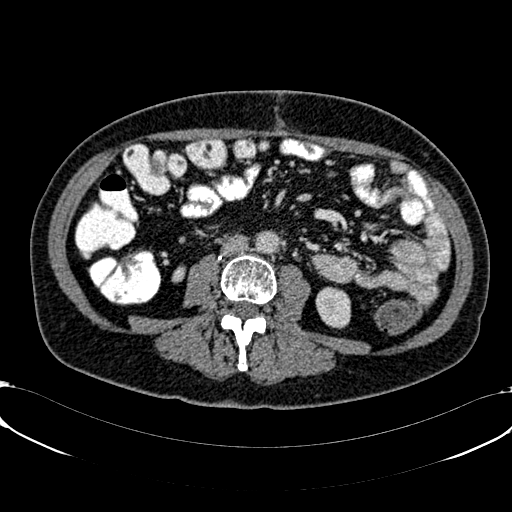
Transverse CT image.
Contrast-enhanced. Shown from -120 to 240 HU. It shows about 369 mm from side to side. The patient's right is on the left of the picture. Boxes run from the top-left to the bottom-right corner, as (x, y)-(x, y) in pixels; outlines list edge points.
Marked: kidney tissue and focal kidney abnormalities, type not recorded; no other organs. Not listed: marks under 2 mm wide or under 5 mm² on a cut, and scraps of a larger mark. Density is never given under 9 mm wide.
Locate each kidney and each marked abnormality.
Right kidney (170, 265)-(187, 285). Left kidney tissue: outline (328, 287) (341, 289) (348, 295) (350, 299) (351, 318) (347, 327) (343, 329) (333, 328) (327, 325) (322, 320) (317, 311) (316, 296) (321, 290), cut through its lower third.
No abnormality is recorded in either kidney on this cut.